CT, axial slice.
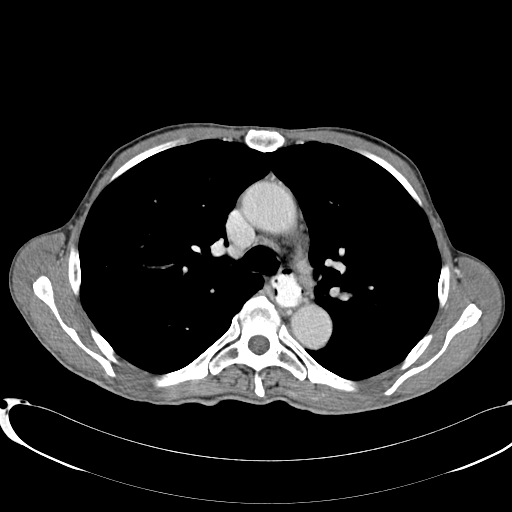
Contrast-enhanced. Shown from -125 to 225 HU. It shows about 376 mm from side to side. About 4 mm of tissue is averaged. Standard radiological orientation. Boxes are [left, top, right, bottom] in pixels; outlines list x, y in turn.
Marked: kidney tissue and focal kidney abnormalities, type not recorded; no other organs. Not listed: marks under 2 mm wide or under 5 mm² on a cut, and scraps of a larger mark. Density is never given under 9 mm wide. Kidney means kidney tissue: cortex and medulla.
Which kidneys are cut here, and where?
No kidney is on this slice, which lies roughly 16 cm above the level of the kidneys.
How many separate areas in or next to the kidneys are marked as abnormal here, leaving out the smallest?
None.